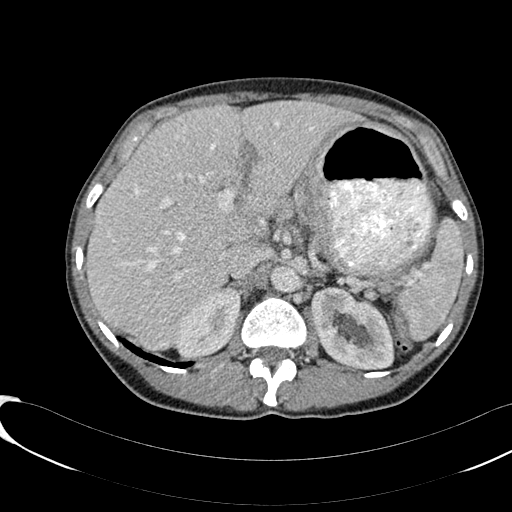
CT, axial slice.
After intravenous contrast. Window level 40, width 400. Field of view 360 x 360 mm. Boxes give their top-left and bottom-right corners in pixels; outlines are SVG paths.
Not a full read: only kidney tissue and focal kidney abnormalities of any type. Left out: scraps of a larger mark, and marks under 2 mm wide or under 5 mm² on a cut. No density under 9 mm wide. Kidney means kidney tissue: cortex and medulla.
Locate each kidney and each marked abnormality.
Right kidney tissue: x1=176 y1=287 x2=242 y2=362, cut through its upper pole. Left kidney tissue: x1=310 y1=286 x2=396 y2=372.
No focal abnormality is marked in either kidney on this image.